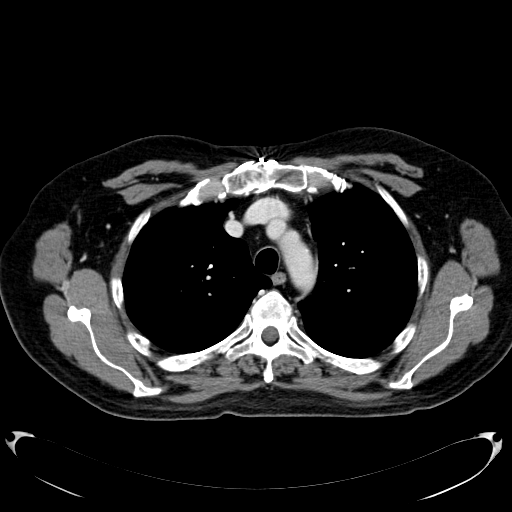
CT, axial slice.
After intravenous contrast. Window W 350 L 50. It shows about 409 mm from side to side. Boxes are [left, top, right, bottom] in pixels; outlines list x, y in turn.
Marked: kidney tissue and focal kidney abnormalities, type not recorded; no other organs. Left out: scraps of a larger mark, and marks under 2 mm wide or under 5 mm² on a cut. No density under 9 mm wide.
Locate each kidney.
The slice lies above the level of the kidneys, by about 19 cm; no kidney tissue is cut.
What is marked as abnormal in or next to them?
None.